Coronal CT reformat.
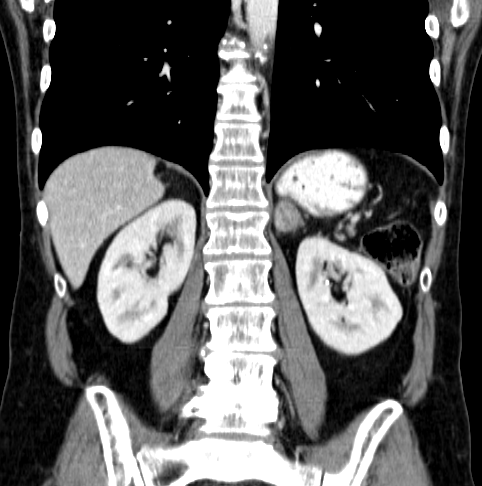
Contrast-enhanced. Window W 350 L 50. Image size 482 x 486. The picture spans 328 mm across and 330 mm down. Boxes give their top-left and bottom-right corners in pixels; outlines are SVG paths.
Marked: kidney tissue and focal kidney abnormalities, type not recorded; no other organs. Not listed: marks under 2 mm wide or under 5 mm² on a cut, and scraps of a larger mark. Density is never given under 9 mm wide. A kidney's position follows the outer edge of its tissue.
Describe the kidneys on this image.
Right kidney tissue: outline M172 199L186 201L195 212V244L190 266L181 284L169 296L168 309L164 318L144 337L133 343H125L113 335L107 329L106 324L101 315L96 296L98 274L104 260L105 253L110 247L113 239L120 232L121 228L164 201Z. Left kidney tissue: outline M313 237L327 238L331 242L351 252H354L361 256H365L377 263L381 268L403 309L402 318L396 327L390 332L384 340L359 354H344L325 344L313 328L305 313L304 306L302 304L297 288L296 261L298 249L302 242L308 238Z.
No focal lesion is recorded in either kidney on this cut.